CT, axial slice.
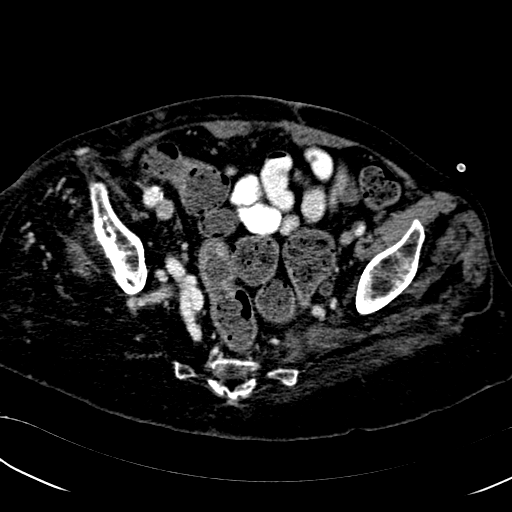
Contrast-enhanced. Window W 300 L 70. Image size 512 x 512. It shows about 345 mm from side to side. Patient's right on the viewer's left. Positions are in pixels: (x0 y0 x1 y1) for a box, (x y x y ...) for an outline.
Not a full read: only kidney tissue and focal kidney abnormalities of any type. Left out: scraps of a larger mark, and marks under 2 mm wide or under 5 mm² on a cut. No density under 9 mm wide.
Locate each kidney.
The slice lies below the level of the kidney, by about 13 cm; no kidney tissue is cut.
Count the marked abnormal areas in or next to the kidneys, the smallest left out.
None.